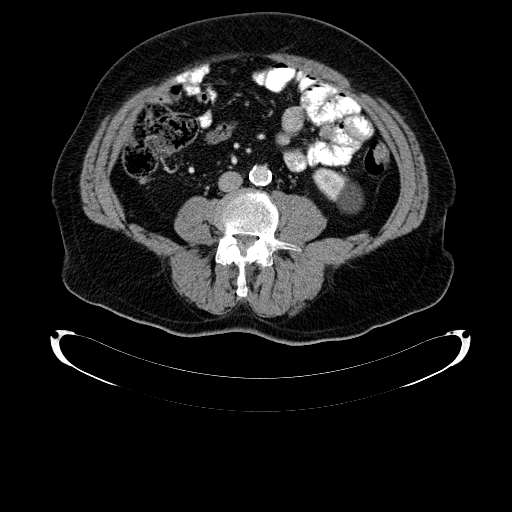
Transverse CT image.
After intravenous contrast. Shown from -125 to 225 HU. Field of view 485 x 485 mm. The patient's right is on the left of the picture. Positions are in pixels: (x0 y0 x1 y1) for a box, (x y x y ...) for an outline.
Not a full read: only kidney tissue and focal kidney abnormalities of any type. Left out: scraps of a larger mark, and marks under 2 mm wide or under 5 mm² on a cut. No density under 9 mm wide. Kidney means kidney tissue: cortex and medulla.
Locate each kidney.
The right kidney is not seen on this cut. Left kidney tissue: outline (320 169 327 169 334 171 343 176 346 180 338 194 335 202 319 188 315 181 315 173 316 171), at the level of its lower pole.
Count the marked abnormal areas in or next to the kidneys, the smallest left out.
One.
Focal abnormality of the left kidney, posterolateral part, 31 mm, at (335 181 364 215); average density 0 HU, close to water in density, darker than the nearby kidney tissue (about 120 HU).